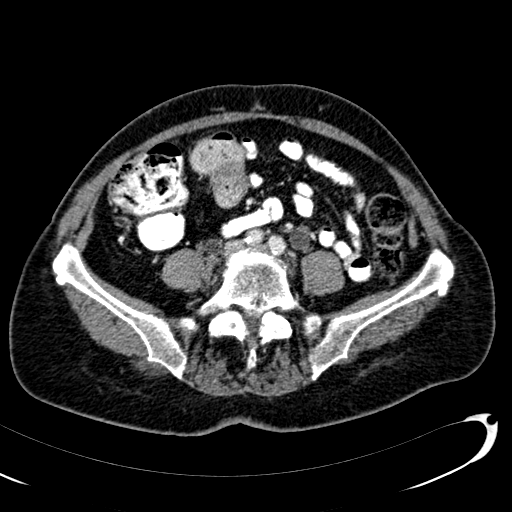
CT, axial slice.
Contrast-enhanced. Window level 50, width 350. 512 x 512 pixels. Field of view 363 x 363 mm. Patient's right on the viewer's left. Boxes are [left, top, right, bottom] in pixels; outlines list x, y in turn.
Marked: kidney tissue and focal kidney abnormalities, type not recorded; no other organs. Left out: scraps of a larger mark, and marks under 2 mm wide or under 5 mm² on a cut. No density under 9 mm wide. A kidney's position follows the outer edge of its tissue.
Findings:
This slice is less than 3 cm below the level of the kidneys and shows no kidney.